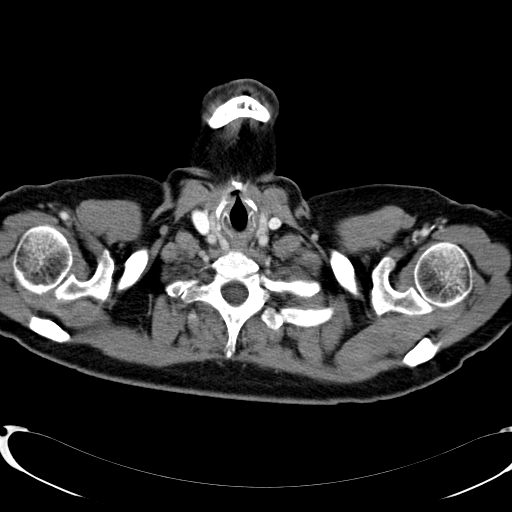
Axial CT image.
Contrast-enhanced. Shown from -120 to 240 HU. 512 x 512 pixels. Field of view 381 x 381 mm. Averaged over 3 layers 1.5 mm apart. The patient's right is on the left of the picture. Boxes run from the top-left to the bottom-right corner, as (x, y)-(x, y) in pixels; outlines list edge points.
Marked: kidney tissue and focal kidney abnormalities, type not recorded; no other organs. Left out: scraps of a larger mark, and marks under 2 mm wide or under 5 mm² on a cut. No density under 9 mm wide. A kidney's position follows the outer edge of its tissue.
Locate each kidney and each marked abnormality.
This slice is roughly 26 cm above the level of the kidneys and shows no kidney.